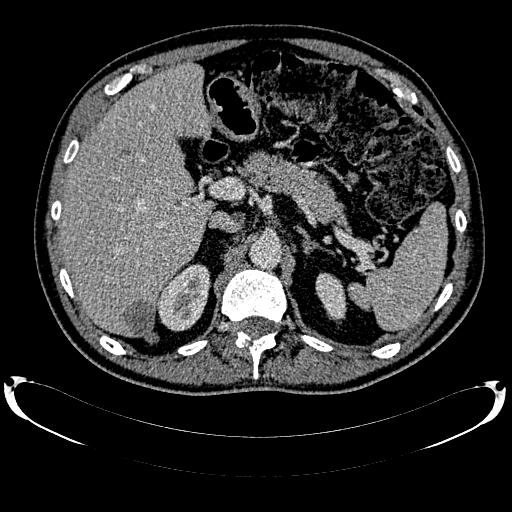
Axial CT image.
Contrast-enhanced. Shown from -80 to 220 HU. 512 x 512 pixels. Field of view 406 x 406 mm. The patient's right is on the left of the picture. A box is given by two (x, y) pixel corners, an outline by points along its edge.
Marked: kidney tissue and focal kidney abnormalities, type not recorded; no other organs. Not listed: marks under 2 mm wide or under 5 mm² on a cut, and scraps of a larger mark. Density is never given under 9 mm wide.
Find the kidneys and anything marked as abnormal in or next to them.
The right renal parenchyma is at (157, 263)-(212, 333), at the level of its upper pole. The left renal parenchyma is at (315, 271)-(348, 321), at the level of its upper pole.
No focal abnormality is marked in either kidney on this image.